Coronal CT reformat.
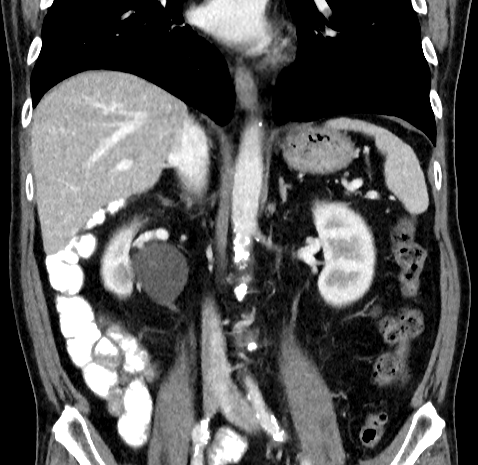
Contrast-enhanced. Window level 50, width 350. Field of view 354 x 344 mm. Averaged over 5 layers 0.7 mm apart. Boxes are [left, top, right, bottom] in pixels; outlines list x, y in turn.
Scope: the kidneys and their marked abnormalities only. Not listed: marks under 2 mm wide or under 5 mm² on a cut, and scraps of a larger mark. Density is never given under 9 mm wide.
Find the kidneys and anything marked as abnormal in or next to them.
Right kidney tissue: outline [129, 227, 134, 228, 134, 236, 131, 241, 129, 250, 130, 279, 132, 289, 127, 297, 120, 297, 110, 291, 104, 283, 102, 276, 103, 256, 111, 239, 118, 232]. Left kidney tissue: outline [319, 204, 342, 204, 348, 207, 362, 218, 373, 239, 374, 271, 370, 286, 368, 290, 360, 298, 342, 307, 334, 307, 326, 303, 322, 298, 318, 288, 319, 276, 325, 264, 323, 250, 320, 245, 319, 235, 316, 230, 314, 222, 314, 209].
No lesion is recorded in either kidney on this cut.